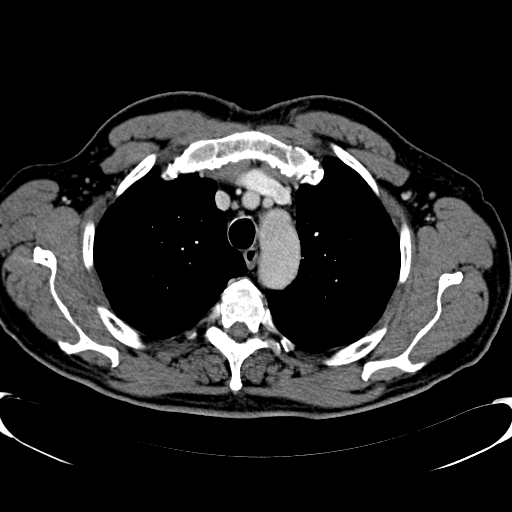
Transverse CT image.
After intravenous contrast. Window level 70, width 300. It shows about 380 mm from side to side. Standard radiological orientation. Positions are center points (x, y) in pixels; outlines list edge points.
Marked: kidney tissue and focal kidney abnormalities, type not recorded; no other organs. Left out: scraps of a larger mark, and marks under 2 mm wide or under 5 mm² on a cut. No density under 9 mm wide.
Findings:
No kidney is on this slice, which lies about 22 cm above the level of the kidneys.